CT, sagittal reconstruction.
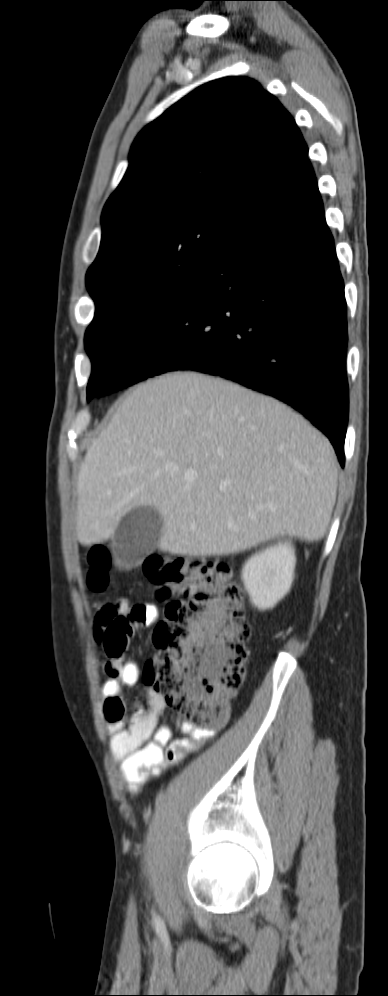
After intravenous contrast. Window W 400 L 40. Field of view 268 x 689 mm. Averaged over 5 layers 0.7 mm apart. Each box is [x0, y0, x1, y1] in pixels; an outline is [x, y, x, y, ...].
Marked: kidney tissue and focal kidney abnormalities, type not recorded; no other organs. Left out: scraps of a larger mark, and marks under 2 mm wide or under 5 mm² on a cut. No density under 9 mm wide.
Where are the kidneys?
Right kidney tissue: outline [283, 543, 289, 543, 294, 553, 295, 563, 292, 572, 290, 586, 286, 596, 283, 599, 278, 601, 272, 607, 259, 609, 253, 605, 252, 601, 248, 598, 249, 594, 242, 579, 244, 564, 254, 555, 270, 547].
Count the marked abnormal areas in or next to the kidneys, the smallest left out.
None.
No focal abnormality is marked in the right kidney on this image.